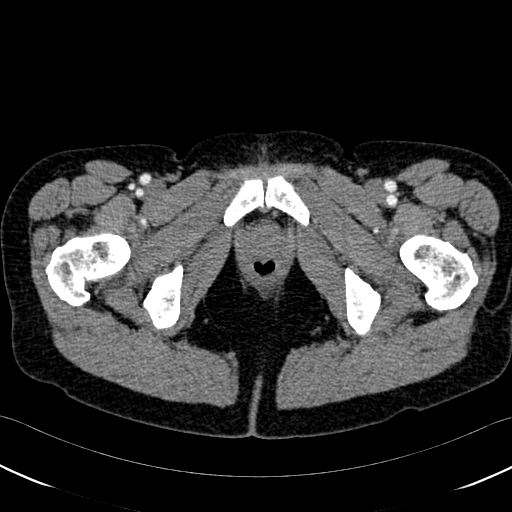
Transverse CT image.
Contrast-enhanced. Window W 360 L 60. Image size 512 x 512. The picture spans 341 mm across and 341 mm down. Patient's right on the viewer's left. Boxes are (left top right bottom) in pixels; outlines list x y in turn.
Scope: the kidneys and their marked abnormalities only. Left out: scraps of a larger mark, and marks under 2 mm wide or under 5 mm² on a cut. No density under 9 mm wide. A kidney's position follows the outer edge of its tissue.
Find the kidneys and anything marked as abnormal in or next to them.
No kidney is on this slice, which lies about 21 cm below the level of the kidneys.